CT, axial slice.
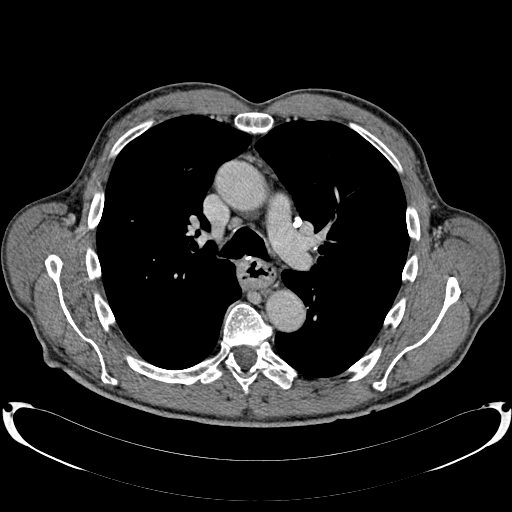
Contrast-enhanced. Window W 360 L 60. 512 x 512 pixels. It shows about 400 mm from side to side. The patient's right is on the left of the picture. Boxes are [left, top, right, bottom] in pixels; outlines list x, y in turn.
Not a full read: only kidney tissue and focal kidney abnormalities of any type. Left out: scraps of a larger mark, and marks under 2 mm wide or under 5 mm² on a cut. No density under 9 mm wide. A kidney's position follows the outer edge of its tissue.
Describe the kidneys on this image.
The slice lies above the level of the kidneys, by roughly 12 cm; no kidney tissue is cut.